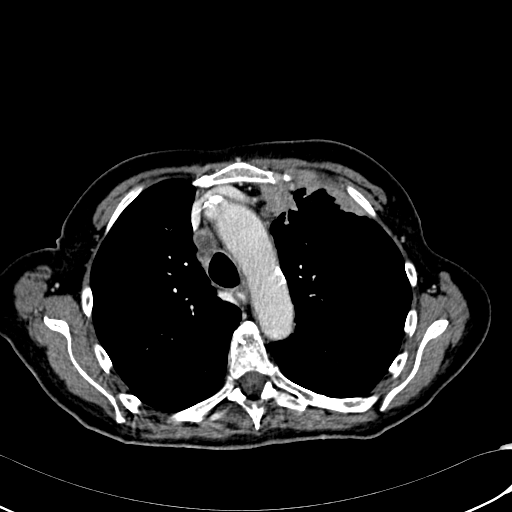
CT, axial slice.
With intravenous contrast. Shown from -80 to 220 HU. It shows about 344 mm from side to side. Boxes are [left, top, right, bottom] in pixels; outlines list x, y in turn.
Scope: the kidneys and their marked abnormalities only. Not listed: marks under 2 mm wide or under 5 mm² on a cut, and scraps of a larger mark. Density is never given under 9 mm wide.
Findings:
The slice lies above the level of the kidneys, by about 17 cm; no kidney tissue is cut.